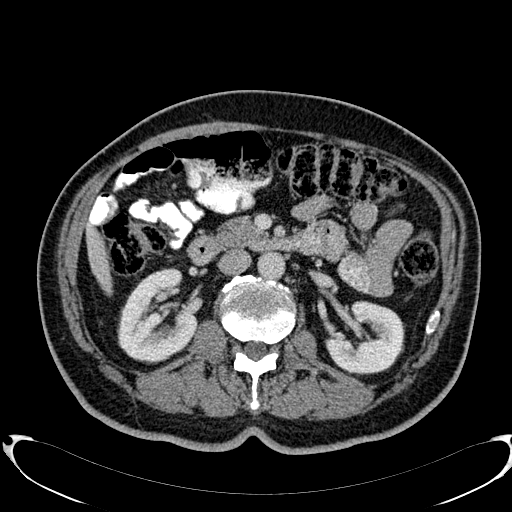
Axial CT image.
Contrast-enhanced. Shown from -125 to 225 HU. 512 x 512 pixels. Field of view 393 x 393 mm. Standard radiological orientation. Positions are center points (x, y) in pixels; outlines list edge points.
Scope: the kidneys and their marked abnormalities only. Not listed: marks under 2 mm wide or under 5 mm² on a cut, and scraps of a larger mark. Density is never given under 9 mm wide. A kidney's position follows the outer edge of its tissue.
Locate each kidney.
Right kidney tissue: outline (171, 268) (174, 270) (178, 270) (181, 272) (180, 283) (176, 287) (166, 288) (163, 291) (157, 293) (151, 299) (149, 311) (146, 315) (148, 317) (151, 314) (159, 314) (162, 320) (155, 328) (155, 330) (159, 332) (166, 332) (169, 328) (175, 325) (178, 314) (183, 312) (183, 313) (187, 307) (192, 311) (195, 319) (197, 320) (197, 327) (195, 328) (194, 334) (190, 338) (189, 343) (184, 348) (174, 353) (172, 356) (166, 358) (163, 361) (145, 361) (129, 356) (129, 354) (121, 348) (119, 340) (119, 328) (122, 309) (124, 308) (126, 302) (128, 301) (130, 294) (142, 280) (144, 280) (147, 276) (154, 274) (155, 272) (162, 270) (170, 270), at the level of its middle third. Left kidney tissue: outline (360, 301) (370, 302) (371, 304) (387, 307) (388, 309) (392, 310) (403, 323) (404, 340) (403, 348) (401, 349) (399, 356) (397, 357) (396, 361) (393, 363) (392, 366) (386, 370) (379, 371) (378, 373) (349, 373) (348, 371) (341, 369) (337, 365) (334, 359) (331, 357) (330, 353) (328, 352) (327, 348) (327, 340) (331, 339) (332, 337) (335, 339) (338, 339) (340, 336) (344, 336) (344, 338) (349, 340) (355, 348) (360, 347) (363, 344) (368, 344) (371, 341) (377, 340) (379, 338) (377, 332) (374, 330) (371, 322) (358, 322) (356, 316) (353, 314) (352, 305), cut through its middle third.
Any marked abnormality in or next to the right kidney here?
No. The right kidney shows no marked abnormality here.
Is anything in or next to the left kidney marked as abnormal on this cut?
No. The left kidney shows no marked abnormality here.